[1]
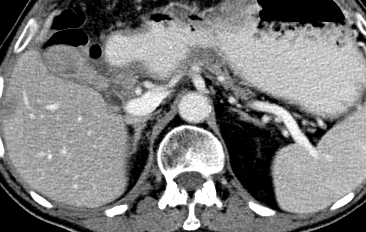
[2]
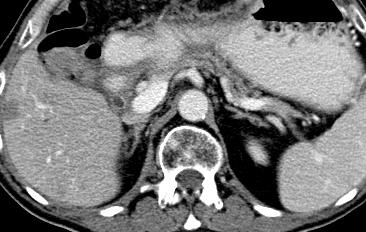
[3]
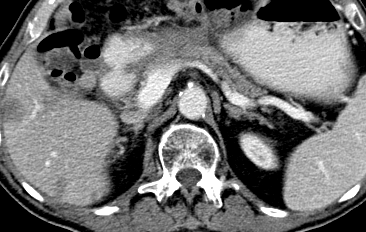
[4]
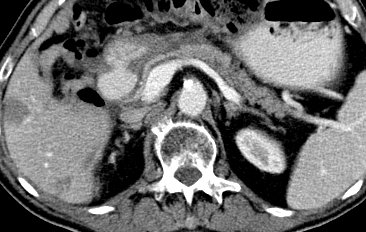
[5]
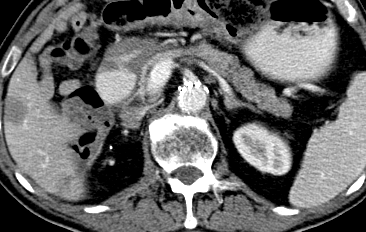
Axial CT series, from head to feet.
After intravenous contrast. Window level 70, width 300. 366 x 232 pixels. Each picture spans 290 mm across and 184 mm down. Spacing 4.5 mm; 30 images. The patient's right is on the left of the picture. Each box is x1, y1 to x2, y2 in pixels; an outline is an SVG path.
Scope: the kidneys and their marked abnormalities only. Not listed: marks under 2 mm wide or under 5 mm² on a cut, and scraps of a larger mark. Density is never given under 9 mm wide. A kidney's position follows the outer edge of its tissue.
Left kidney: first seen on image 2. Image 4: left kidney x1=233 y1=126 x2=288 y2=175. Images 1 to 5: no focal abnormality recorded.
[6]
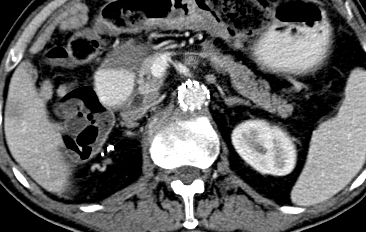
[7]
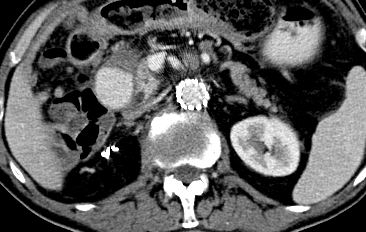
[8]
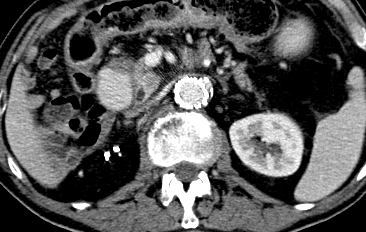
Image 6: left kidney x1=230 y1=117 x2=298 y2=178. No focal abnormality is marked on images 6 to 8.
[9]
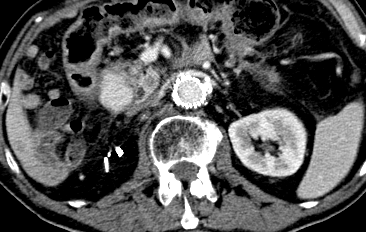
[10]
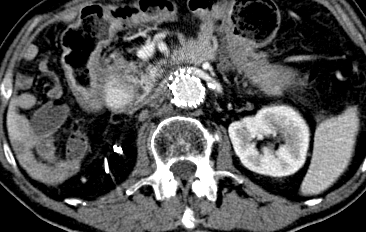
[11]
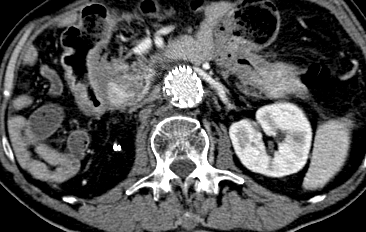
On image 10, left kidney x1=226 y1=104 x2=311 y2=180. The left kidney shows a focal abnormality that goes on past image 11.
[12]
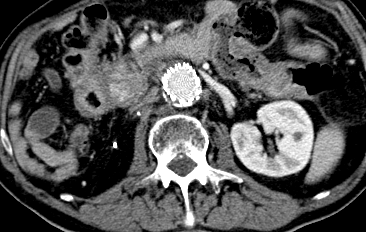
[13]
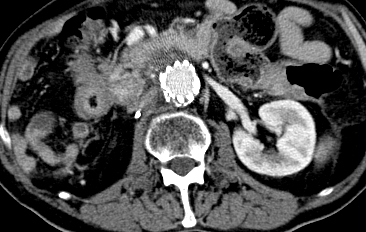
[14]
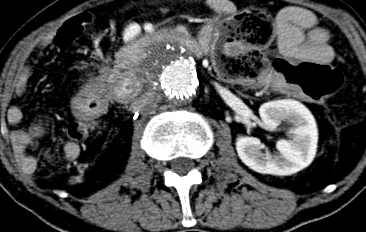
Image 14: left kidney outline M281 99H295L298 102L304 104L313 114L316 126L318 127V148L316 149L315 159L304 170L294 175L278 176L257 173L256 171L249 169L240 160L237 148L235 147V141L237 140L238 136H251L258 138L269 151L274 154L277 150V141L281 138H286L287 133L292 128H294L295 126L292 122L289 123L285 121L278 125L266 124L264 120L259 116V108L264 103Z. 0.8 x 0.7 cm focal abnormality of the left kidney, lateral mid portion, seen from image 11 to 12; on image 12 it is at x1=292 y1=131 x2=304 y2=141. A further focal abnormality on the left goes on past image 14.
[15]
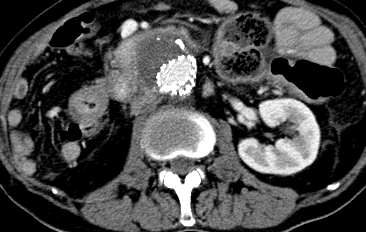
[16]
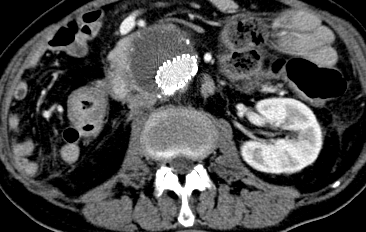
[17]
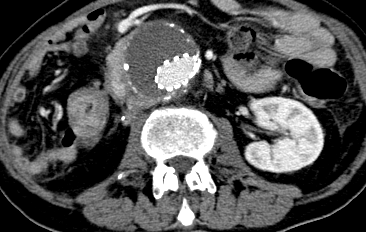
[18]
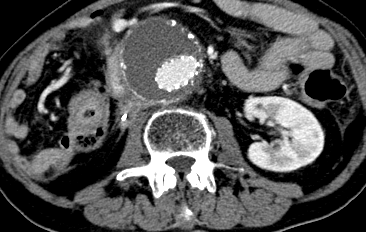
On image 15, left kidney outline M286 98H294L300 100L314 113L316 121L318 122L320 128V145L318 155L316 156V159L313 164L296 174L278 175L259 173L258 171L248 166L239 156V143L240 141L245 140L246 138H256L263 145L274 146L276 142L278 140H281L282 138H285L286 140H293L297 133L293 130V126L290 122L286 121L279 123L277 125H270L264 121L261 114L259 113V104L262 102H265L266 100Z. The left kidney has a focal abnormality of 1.2 x 1.0 cm, anterior mid portion, seen from image 13 to 15; on image 14 it is at x1=278 y1=120 x2=296 y2=134; mean about 5 HU, near water density, darker than the nearby kidney tissue (about 120 HU).
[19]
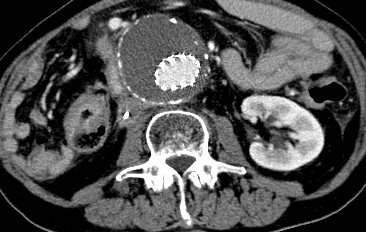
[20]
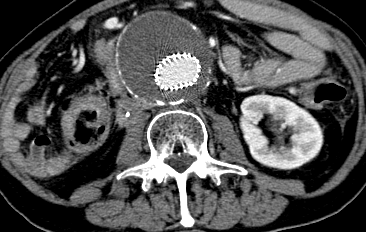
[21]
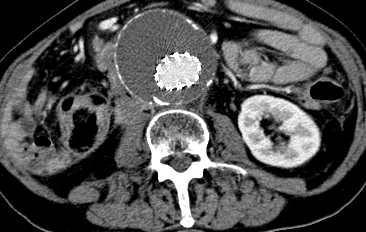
Image 21: left kidney x1=236 y1=93 x2=322 y2=169. No focal abnormality is marked on images 19 to 21.
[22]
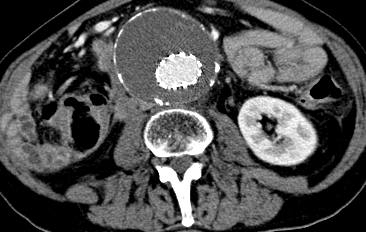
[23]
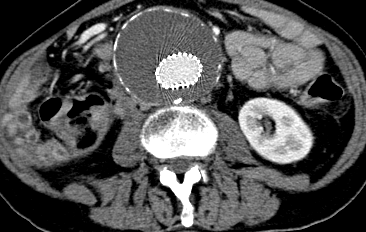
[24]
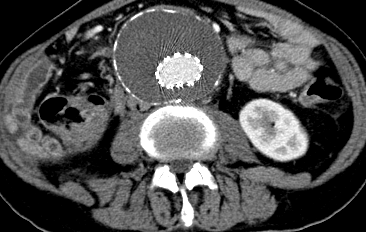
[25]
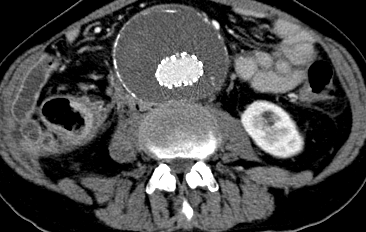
Image 23: left kidney x1=237 y1=96 x2=316 y2=166. The left kidney shows a focal abnormality that goes on past image 25.
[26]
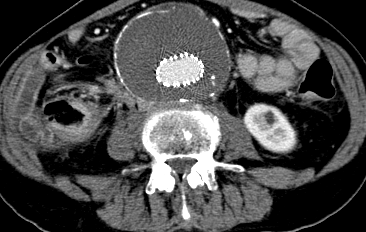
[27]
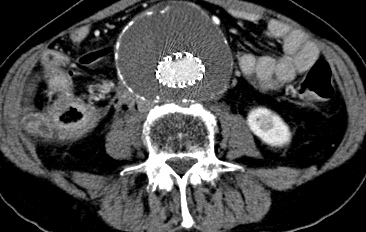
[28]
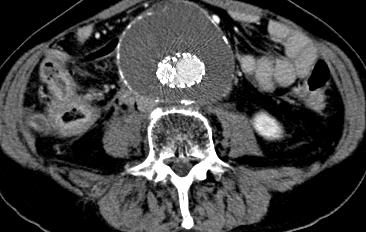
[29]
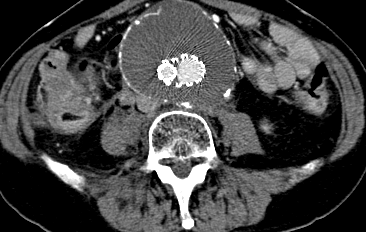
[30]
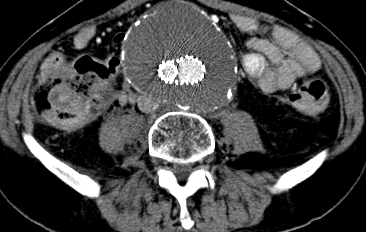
1.2 x 0.8 cm focal abnormality of the left kidney, anterior lower pole, on images 24 to 26, widest on image 26 at x1=264 y1=110 x2=277 y2=127. The left kidney ends on image 28.
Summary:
There is no right kidney.
The left kidney measures about 13 cm from pole to pole (tissue volume about 230 mL), with three marked focal abnormalities seen on these images.